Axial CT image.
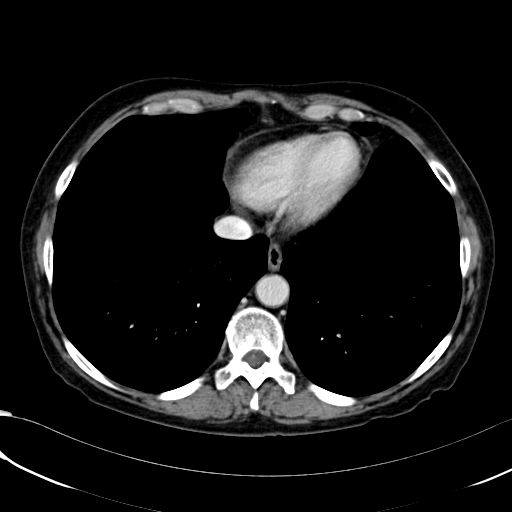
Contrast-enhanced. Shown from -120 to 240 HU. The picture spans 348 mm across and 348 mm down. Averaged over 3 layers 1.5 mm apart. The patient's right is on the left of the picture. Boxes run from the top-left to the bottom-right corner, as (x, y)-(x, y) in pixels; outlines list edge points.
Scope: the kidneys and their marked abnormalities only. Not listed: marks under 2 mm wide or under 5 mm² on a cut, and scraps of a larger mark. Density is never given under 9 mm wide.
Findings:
The slice lies above the level of the kidneys, by about 6 cm; no kidney tissue is cut.